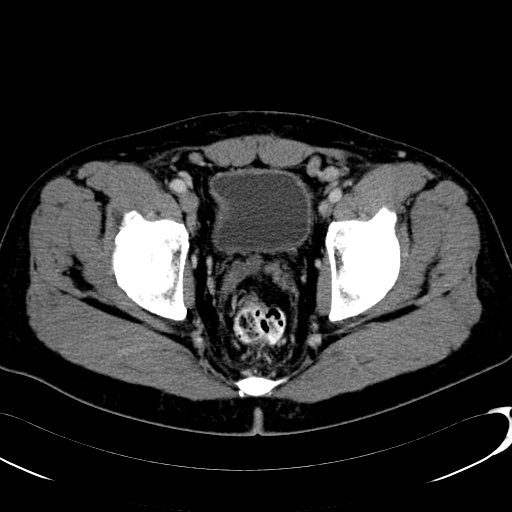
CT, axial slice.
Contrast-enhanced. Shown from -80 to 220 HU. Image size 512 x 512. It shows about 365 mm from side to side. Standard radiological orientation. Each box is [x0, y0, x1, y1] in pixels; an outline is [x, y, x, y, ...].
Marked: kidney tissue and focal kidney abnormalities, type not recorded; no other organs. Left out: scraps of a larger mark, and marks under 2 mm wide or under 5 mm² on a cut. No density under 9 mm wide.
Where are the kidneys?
This slice is about 17 cm below the level of the kidneys and shows no kidney.
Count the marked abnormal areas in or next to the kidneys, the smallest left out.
None.